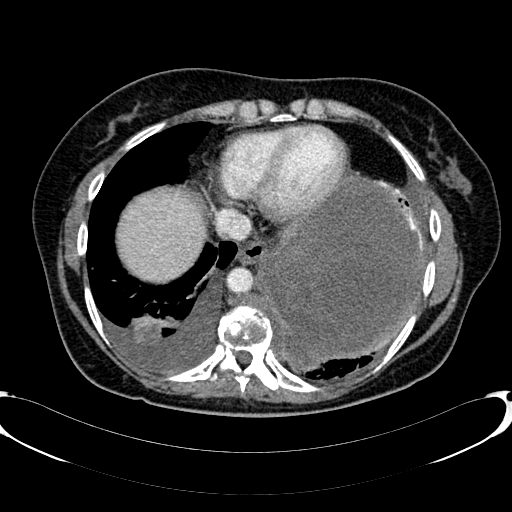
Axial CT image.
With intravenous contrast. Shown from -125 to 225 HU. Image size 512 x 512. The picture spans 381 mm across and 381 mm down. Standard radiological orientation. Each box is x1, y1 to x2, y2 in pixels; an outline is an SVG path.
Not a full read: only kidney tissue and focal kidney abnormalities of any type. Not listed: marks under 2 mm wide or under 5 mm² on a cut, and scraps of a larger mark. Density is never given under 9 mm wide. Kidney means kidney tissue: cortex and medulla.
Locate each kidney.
This slice is about 5 cm above the level of the kidneys and shows no kidney.
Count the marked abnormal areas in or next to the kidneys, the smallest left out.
None.